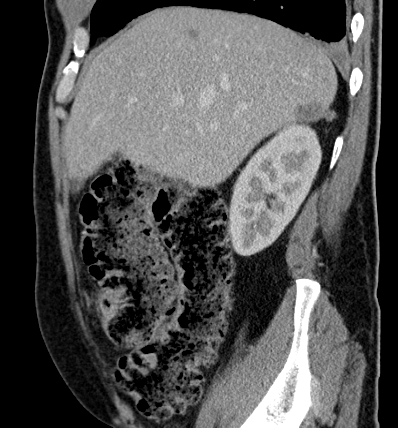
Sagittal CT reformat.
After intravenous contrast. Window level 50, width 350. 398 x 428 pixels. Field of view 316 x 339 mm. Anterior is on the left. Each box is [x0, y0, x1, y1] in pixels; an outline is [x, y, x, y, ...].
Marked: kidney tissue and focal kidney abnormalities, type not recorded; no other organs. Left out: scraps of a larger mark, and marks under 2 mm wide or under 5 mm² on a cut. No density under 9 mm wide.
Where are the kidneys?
Right kidney tissue: [227, 124, 324, 258].
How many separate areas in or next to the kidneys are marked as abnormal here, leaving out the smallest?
None.
No focal abnormality is marked in the right kidney on this image.